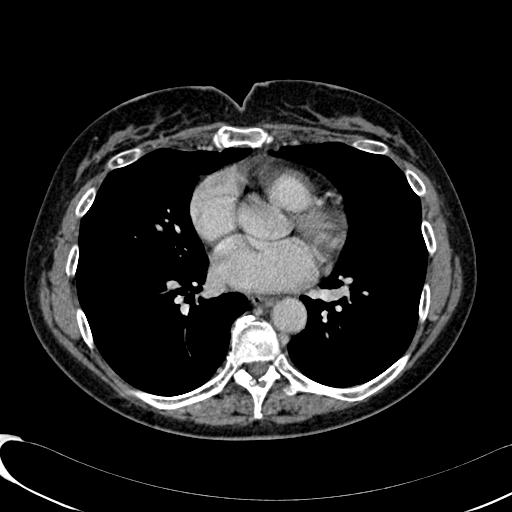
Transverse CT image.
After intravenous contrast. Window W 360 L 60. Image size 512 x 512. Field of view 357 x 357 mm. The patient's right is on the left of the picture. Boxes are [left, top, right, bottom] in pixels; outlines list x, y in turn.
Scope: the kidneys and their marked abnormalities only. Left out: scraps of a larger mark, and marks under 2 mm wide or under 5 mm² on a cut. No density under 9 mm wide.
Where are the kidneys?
This slice is about 11 cm above the level of the kidneys and shows no kidney.
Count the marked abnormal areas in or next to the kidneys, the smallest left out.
None.